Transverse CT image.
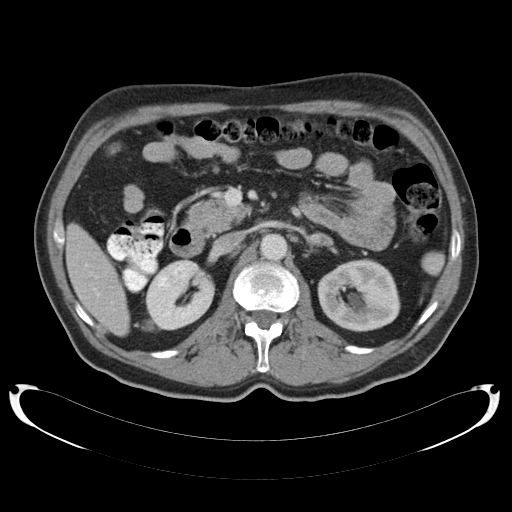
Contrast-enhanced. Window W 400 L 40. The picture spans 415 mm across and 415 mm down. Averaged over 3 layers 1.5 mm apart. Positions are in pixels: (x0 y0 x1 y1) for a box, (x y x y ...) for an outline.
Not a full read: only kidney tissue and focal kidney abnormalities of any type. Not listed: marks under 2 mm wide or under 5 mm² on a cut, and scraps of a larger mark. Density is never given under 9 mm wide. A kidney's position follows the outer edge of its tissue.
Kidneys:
Right kidney tissue: outline (182 260 191 261 197 264 199 267 197 268 199 272 191 280 191 282 185 290 178 295 176 299 177 303 179 305 186 304 190 300 197 289 198 291 198 290 198 286 201 282 202 277 209 277 213 281 214 297 209 307 196 321 186 324 186 326 174 330 163 329 158 325 148 310 147 290 149 289 149 287 157 276 165 268 175 262); the slice crosses its interpolar region. Left kidney tissue: outline (357 260 370 260 371 262 384 266 389 271 392 279 394 280 398 296 398 302 400 303 400 310 398 311 394 321 387 324 384 327 377 328 371 331 352 331 351 329 339 326 323 312 321 304 318 299 318 283 324 275 336 269 339 265 350 262 356 262).
No focal lesion is recorded in either kidney on this cut.